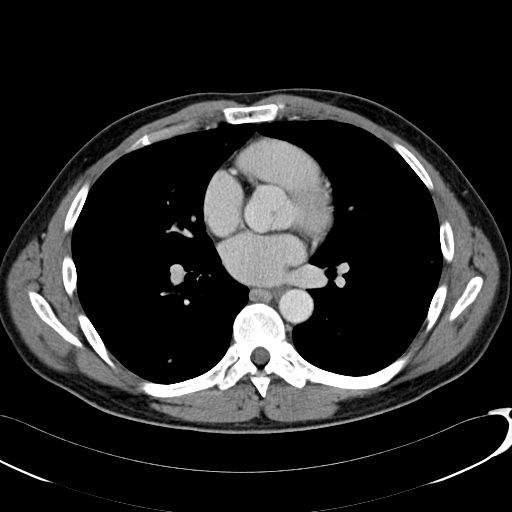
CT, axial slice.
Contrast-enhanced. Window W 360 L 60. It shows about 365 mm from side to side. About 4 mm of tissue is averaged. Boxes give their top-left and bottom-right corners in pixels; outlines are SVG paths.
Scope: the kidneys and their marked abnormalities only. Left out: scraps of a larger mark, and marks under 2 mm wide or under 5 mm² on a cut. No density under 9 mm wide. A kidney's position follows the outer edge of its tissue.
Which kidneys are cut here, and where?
This slice is about 13 cm above the level of the kidneys and shows no kidney.
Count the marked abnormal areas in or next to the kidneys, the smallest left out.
None.